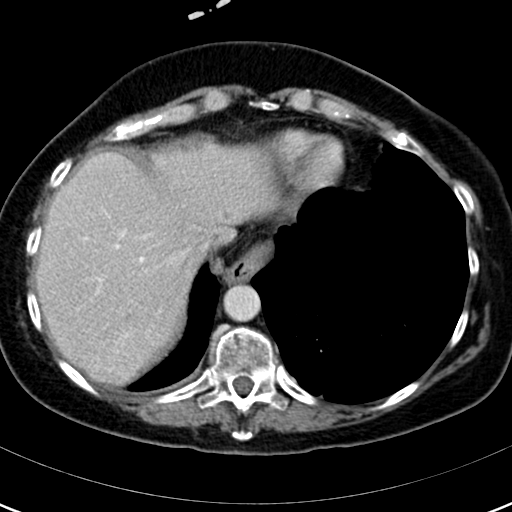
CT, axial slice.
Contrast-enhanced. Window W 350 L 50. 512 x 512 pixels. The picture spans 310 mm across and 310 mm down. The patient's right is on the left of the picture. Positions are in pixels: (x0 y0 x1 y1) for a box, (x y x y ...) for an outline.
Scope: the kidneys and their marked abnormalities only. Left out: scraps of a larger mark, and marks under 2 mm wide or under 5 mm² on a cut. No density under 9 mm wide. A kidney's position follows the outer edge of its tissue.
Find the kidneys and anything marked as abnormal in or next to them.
No kidney is on this slice, which lies roughly 4 cm above the level of the kidneys.